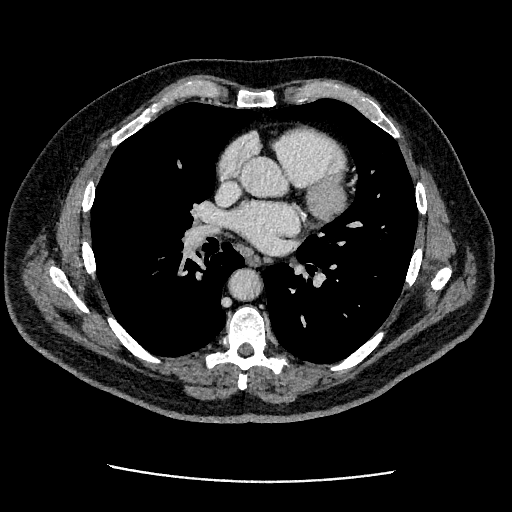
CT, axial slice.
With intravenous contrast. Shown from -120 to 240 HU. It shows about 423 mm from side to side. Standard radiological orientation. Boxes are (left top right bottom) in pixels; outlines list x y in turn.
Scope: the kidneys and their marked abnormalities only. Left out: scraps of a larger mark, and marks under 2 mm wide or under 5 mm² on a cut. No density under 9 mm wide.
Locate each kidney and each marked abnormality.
No kidney is on this slice, which lies about 13 cm above the level of the kidneys.